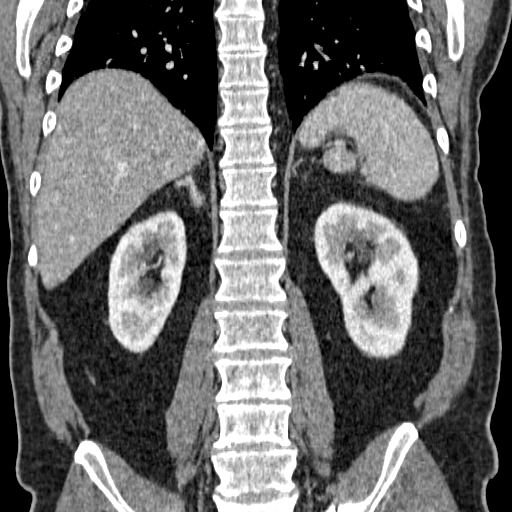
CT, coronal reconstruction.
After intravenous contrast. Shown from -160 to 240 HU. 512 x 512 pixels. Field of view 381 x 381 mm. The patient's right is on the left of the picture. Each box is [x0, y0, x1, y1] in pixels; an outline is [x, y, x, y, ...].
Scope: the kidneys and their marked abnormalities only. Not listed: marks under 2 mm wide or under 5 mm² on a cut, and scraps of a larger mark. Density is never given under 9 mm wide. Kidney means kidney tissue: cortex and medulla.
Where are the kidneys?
Right kidney tissue: [106, 210, 189, 355]. Left kidney [312, 202, 421, 361].
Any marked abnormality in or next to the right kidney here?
No. No lesion is recorded in the right kidney on this cut.
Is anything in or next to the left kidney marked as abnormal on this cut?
No. The left kidney shows no marked lesion here.